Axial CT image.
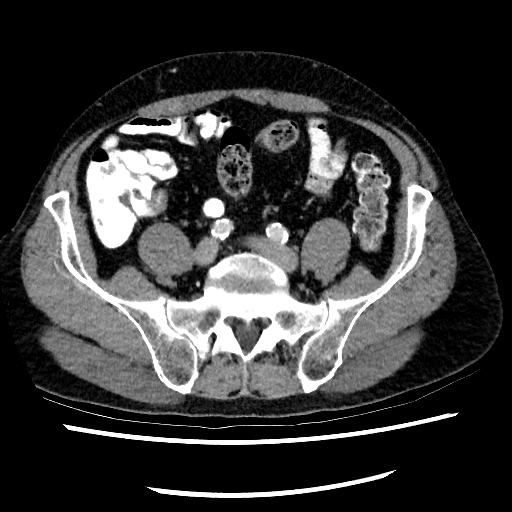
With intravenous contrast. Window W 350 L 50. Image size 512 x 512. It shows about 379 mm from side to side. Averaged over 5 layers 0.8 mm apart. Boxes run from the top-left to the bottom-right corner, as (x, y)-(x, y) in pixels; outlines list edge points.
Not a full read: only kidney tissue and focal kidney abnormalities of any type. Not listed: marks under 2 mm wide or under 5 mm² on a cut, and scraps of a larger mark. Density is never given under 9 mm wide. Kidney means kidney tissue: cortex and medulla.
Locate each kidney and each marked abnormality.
No kidney is on this slice, which lies about 9 cm below the level of the kidneys.